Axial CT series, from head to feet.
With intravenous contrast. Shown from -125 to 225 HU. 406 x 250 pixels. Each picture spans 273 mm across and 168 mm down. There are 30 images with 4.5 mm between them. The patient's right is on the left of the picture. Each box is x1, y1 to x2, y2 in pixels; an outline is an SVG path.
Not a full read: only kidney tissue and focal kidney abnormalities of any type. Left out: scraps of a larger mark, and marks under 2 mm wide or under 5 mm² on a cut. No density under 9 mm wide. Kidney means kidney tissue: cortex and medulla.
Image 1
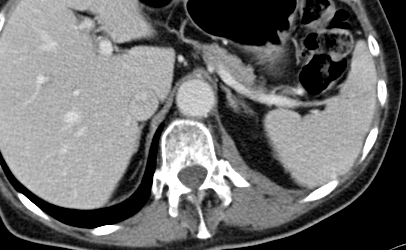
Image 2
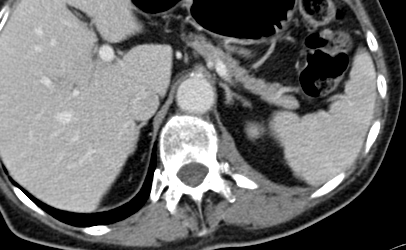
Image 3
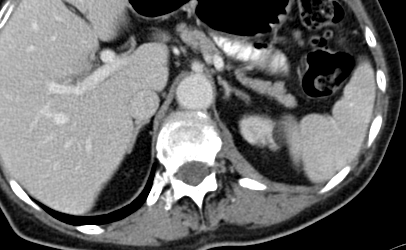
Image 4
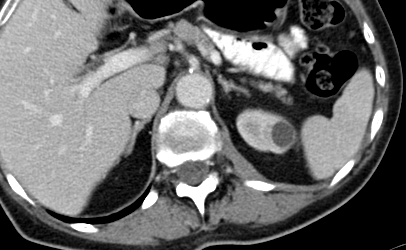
Left kidney: first seen on image 2. On image 3, left kidney outline M246 116L267 117L268 119L272 120L275 124L273 127L274 128L272 132V135L276 144L280 147L278 150H275L272 149L271 147L267 146L266 144H265L264 146H260L259 144H252L249 143L248 141H246L243 138L241 132V120L243 117Z. An abnormality on the left continues beyond image 4.
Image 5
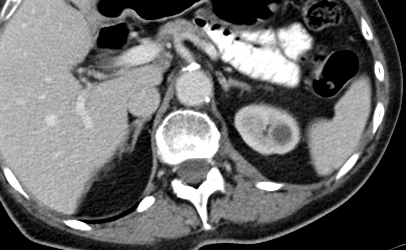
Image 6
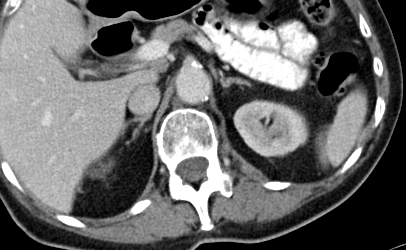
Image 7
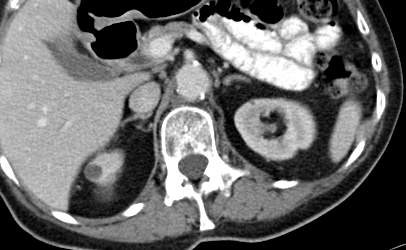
Right kidney: first seen on image 7. On image 5, left kidney x1=232 y1=104 x2=302 y2=157. The left kidney has an abnormality of 18 mm, lateral upper third, seen from image 3 to 5; on image 4 it is at outline M281 120L289 123L294 129L295 133V137L292 141V143L286 147L277 146L274 143L271 135L272 127L277 122Z; average density 0 HU, close to water in density, hypodense to the adjacent parenchyma (115 HU). Abnormality of the left kidney, seen on image 7, x1=249 y1=99 x2=256 y2=106; smaller than 5 mm in this plane. The right kidney shows an abnormality that goes on past image 7.
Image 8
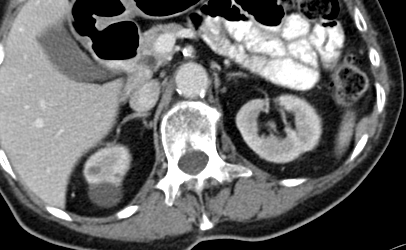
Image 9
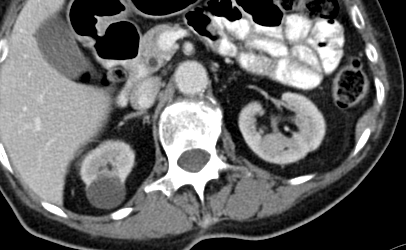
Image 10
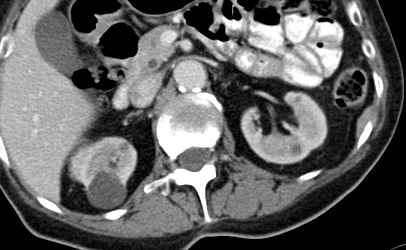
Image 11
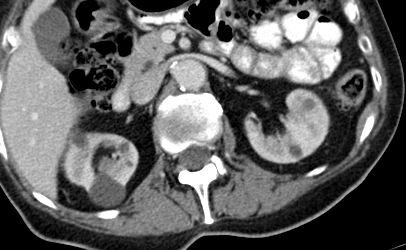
On image 11, right kidney outline M87 133L119 136L128 140L137 150L138 164L136 170L126 183V186H121L104 172H99L98 170L96 172L98 173V177L88 194L81 186L77 185L69 179L65 168L66 155L71 143L81 148H83L88 143L86 138Z and left kidney x1=243 y1=87 x2=331 y2=165. Abnormality of the right kidney, upper third, 12 mm, on images 6 to 8, widest on image 7 at x1=83 y1=163 x2=103 y2=180; about 15 HU inside, near water density. Abnormality of the right kidney, upper third, 6 mm, on images 7 to 8, widest on image 7 at x1=115 y1=172 x2=122 y2=180. Abnormality of the left kidney, anterior middle third, 5 mm, seen on image 10, x1=295 y1=96 x2=301 y2=103. Abnormality of the right kidney, anteromedial upper third, 7 mm, seen from image 10 to 11; on image 11 it is at x1=118 y1=142 x2=129 y2=154. 10 mm abnormality of the left kidney, posterior middle third, on images 10 to 11, widest on image 11 at x1=288 y1=144 x2=303 y2=159. Abnormality of the right kidney, on image 11 at x1=126 y1=160 x2=134 y2=167; under 5 mm on this cut. A further abnormality on the right goes on past image 11. A further abnormality on the left goes on past image 11.
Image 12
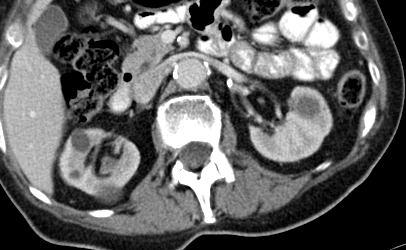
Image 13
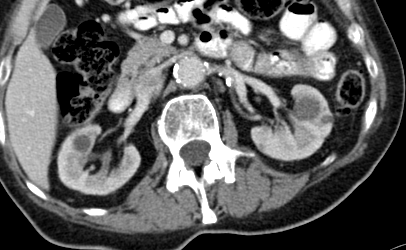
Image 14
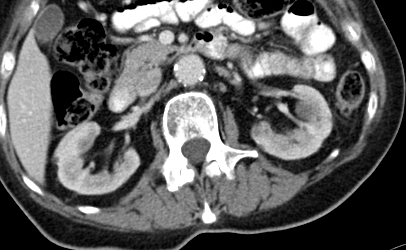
On image 12, left kidney x1=247 y1=84 x2=335 y2=164. 28 mm abnormality of the right kidney, posterior upper third, on images 7 to 12, widest on image 10 at outline M100 171L112 173L120 180V182L124 186H126L127 195L124 203L114 208H97L91 205L86 192L95 175Z; attenuation near 10 HU, near water density. The right kidney has an abnormality of 7 mm, lateral upper third, seen on image 12, x1=69 y1=169 x2=81 y2=179. The right kidney has an abnormality of 17 mm, anterolateral part, at the junction of the middle third and upper third, seen from image 11 to 13; on image 12 it is at outline M76 129H84L85 132L91 139L90 146L85 153L76 151L72 146L71 136L72 133Z; average density 10 HU, close to water in density, hypodense to the adjacent parenchyma (100 HU). The left kidney has an abnormality of 8 mm, lateral middle third, on image 13 at x1=321 y1=115 x2=335 y2=124. Abnormality of the right kidney, lateral part, at the junction of the middle third and upper third, 6 mm, on image 14 at x1=53 y1=156 x2=59 y2=165. Abnormality of the left kidney, anterolateral middle third, 18 mm, seen from image 11 to 14; on image 13 it is at outline M306 96L310 98H314L319 101L320 103V113L318 117L312 121L309 120L305 121L299 119L295 115L293 110V105L302 97Z; mean about 30 HU, lower than the kidney tissue beside it (about 110 HU). The left kidney has an abnormality of 5 mm, medial middle third, on images 13 to 14, widest on image 14 at x1=256 y1=143 x2=265 y2=151. Another abnormality on the left continues beyond image 14.
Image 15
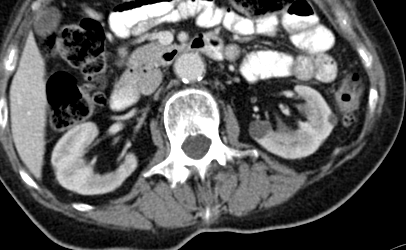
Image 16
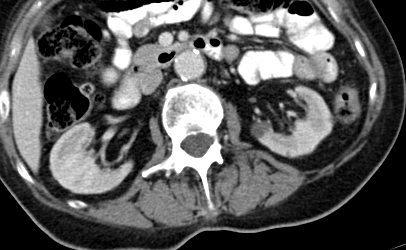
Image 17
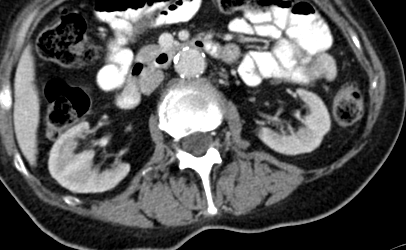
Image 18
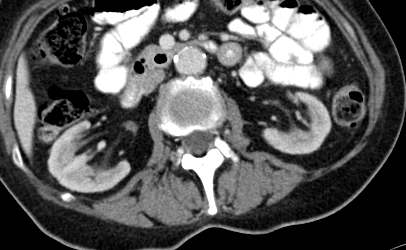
Image 18: right kidney x1=46 y1=119 x2=132 y2=195 and left kidney x1=262 y1=90 x2=333 y2=156. 10 mm abnormality of the left kidney, lateral part, at the junction of the lower third and middle third, on images 14 to 16, widest on image 15 at x1=327 y1=111 x2=339 y2=128. Left renal abnormality, on image 16 at x1=285 y1=152 x2=290 y2=158; smaller than 5 mm in this plane. The left kidney has an abnormality of 16 mm, medial middle third, on images 14 to 17, widest on image 15 at outline M252 121H262L263 122L266 121L269 122L273 131L264 138L255 140L253 138H251L248 132L249 124Z; mean about 10 HU, close to water in density, hypodense to the adjacent parenchyma (100 HU).
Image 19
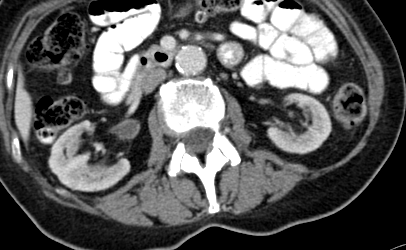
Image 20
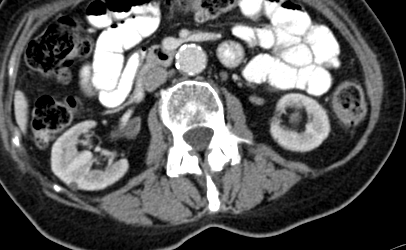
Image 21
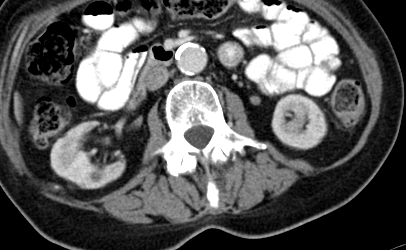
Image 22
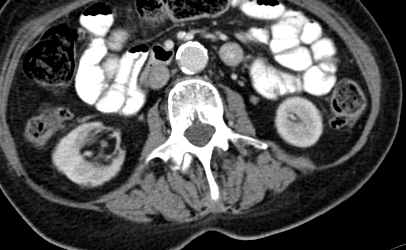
On image 19, right kidney x1=47 y1=119 x2=132 y2=194 and left kidney x1=265 y1=92 x2=333 y2=155. Abnormality of the right kidney, posterior middle third, 6 mm, on image 20 at x1=68 y1=180 x2=79 y2=192. 8 mm abnormality of the right kidney, posteromedial part, at the junction of the lower third and middle third, on images 20 to 21, widest on image 21 at x1=90 y1=171 x2=103 y2=182. Abnormality of the right kidney, posterior part, at the junction of the lower third and middle third, 7 mm, seen on image 22, x1=86 y1=181 x2=92 y2=187.
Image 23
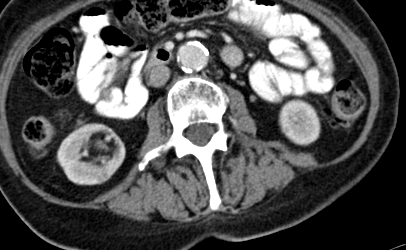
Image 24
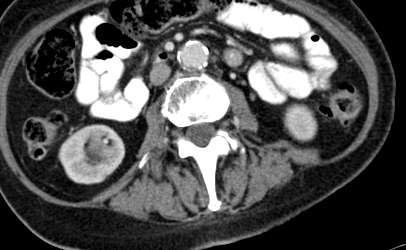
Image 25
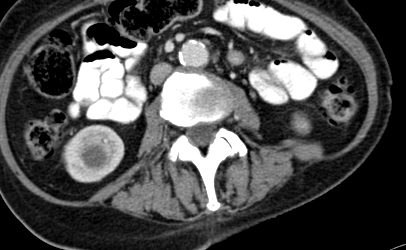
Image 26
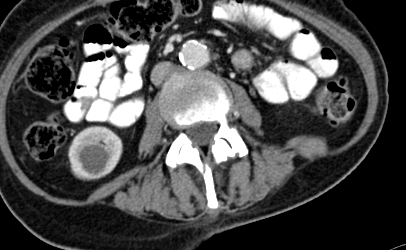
On image 25, right kidney x1=63 y1=124 x2=126 y2=185 and left kidney x1=289 y1=109 x2=312 y2=136. An abnormality on the right continues beyond image 26. Left kidney: last seen on image 25.
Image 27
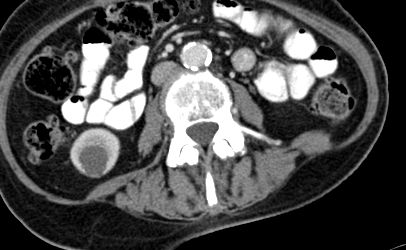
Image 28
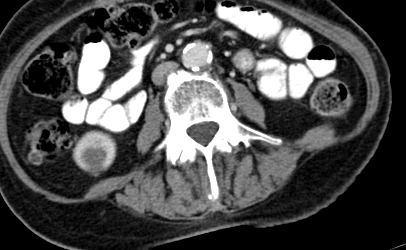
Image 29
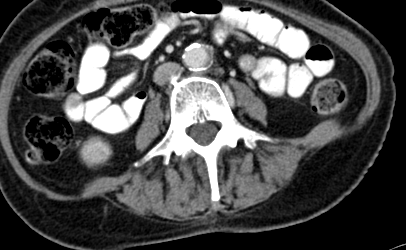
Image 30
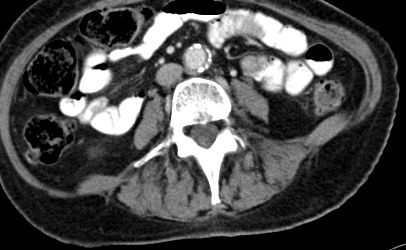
On image 27, right kidney x1=69 y1=127 x2=121 y2=180. The right kidney has an abnormality of 20 mm, lower third, seen from image 24 to 28; on image 27 it is at outline M90 147H101L105 150L106 153L105 169L100 174H88L83 169V165L80 161L81 153L86 148Z; attenuation near 20 HU, darker than the nearby kidney tissue (about 120 HU). Right kidney: last seen on image 29.
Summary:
Right kidney: about 11 cm long, about 100 mL of kidney tissue, twelve marked abnormalities seen on these images.
The left kidney measures about 11.5 cm from pole to pole (tissue volume about 110 mL), with ten marked abnormalities seen on these images.